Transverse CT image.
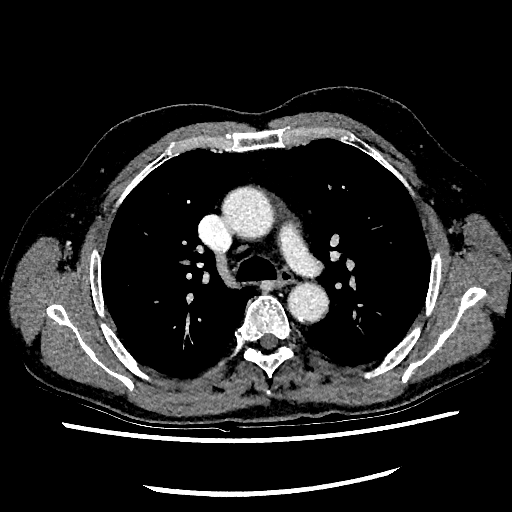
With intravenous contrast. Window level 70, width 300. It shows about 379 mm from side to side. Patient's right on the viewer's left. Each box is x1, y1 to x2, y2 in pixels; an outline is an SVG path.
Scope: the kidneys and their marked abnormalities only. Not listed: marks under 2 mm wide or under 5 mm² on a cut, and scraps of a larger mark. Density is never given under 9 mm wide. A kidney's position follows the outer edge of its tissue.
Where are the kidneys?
This slice is about 19 cm above the level of the kidneys and shows no kidney.
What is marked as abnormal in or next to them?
None.